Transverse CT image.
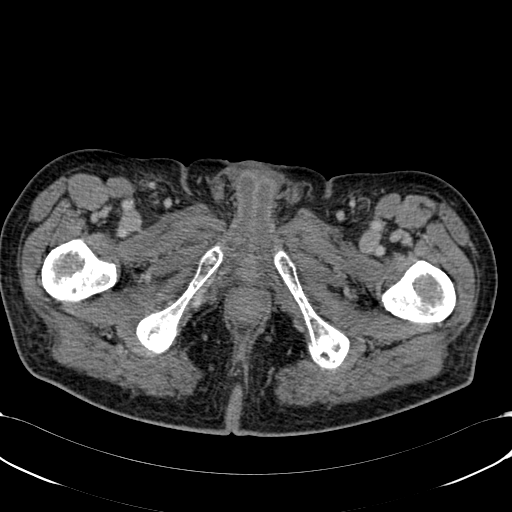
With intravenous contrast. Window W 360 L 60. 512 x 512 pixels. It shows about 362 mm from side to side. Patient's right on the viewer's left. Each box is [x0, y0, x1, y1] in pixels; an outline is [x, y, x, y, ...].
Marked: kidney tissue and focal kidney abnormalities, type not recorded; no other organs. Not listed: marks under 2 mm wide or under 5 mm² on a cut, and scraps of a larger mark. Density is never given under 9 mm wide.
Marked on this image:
The slice lies below the level of the kidneys, by roughly 22 cm; no kidney tissue is cut.